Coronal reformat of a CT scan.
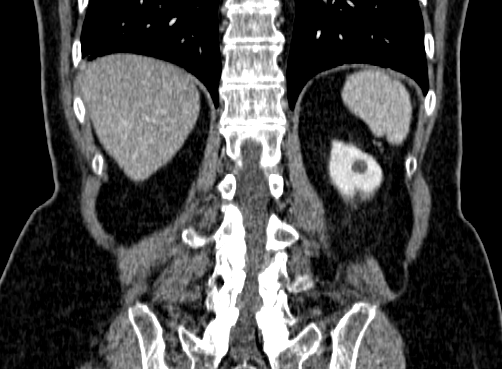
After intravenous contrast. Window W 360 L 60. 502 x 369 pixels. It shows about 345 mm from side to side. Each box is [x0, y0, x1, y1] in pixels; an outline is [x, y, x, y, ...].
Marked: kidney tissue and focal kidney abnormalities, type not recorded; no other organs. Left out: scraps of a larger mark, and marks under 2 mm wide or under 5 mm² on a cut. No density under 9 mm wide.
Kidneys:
The right kidney is not seen on this cut. The left renal parenchyma is at [327, 140, 385, 196].
Focal abnormality of the left kidney, 11 x 10 mm, at [351, 159, 368, 176]; mean about 5 HU, close to water in density, darker than the nearby kidney tissue (about 180 HU).